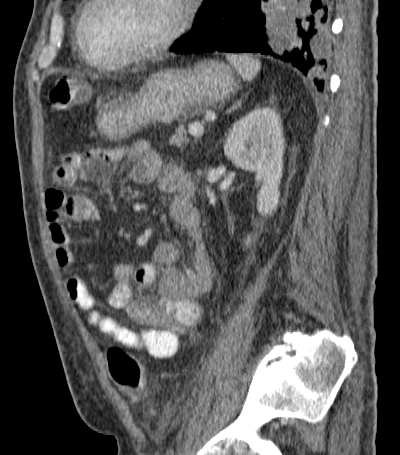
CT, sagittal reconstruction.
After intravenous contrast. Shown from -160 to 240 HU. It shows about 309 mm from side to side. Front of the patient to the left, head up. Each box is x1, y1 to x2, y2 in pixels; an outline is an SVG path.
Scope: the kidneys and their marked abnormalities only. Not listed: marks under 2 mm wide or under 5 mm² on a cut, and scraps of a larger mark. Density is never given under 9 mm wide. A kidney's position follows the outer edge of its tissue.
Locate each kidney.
The left renal parenchyma is at x1=222 y1=105 x2=286 y2=218.
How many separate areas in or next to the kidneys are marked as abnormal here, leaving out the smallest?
None.
The left kidney shows no marked lesion here.